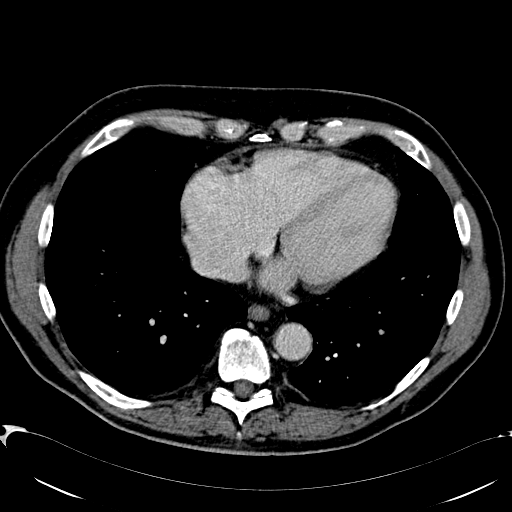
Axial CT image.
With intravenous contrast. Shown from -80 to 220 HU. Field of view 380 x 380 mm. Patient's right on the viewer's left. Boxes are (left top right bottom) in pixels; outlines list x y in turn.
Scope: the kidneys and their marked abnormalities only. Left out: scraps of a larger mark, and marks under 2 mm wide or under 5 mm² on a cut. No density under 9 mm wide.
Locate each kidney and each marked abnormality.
The slice lies above the level of the kidney, by about 9 cm; no kidney tissue is cut.